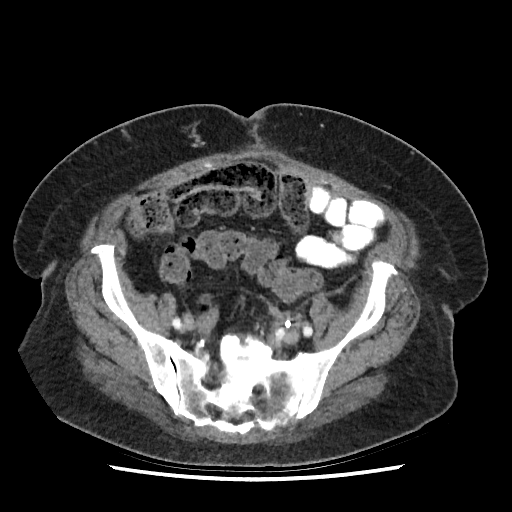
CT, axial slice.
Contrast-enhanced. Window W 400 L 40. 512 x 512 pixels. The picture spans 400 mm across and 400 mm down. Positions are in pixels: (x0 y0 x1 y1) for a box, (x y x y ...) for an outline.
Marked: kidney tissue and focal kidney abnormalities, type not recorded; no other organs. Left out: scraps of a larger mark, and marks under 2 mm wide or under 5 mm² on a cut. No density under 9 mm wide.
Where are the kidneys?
The slice lies below the level of the kidneys, by about 7 cm; no kidney tissue is cut.
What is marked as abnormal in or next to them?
None.